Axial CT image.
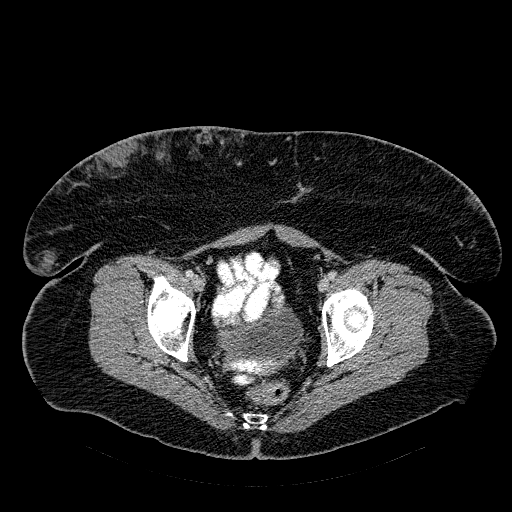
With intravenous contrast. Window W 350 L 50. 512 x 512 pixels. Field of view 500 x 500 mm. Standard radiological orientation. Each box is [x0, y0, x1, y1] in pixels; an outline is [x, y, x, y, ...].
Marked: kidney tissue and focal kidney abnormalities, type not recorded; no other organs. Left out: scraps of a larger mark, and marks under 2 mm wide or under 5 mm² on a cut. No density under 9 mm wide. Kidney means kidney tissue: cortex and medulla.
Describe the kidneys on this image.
This slice is roughly 18 cm below the level of the kidneys and shows no kidney.